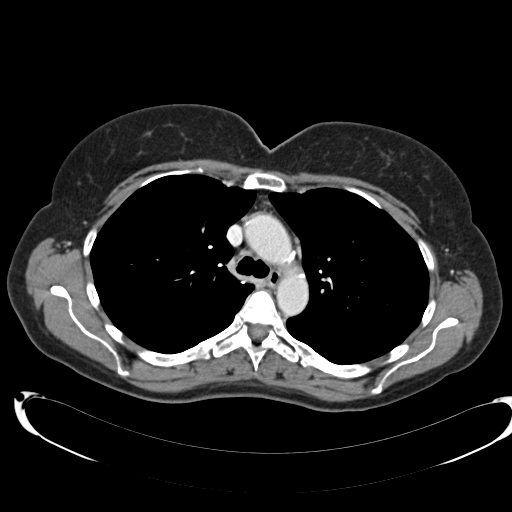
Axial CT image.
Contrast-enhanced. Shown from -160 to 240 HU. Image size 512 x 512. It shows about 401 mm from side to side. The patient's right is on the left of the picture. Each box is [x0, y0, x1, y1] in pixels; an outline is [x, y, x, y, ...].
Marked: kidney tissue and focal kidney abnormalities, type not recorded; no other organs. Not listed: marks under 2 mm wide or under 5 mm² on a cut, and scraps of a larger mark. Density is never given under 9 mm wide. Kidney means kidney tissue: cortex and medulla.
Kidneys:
The slice lies above the level of the kidneys, by roughly 19 cm; no kidney tissue is cut.